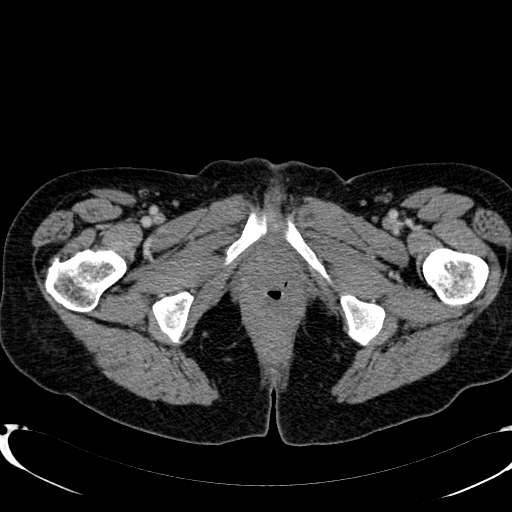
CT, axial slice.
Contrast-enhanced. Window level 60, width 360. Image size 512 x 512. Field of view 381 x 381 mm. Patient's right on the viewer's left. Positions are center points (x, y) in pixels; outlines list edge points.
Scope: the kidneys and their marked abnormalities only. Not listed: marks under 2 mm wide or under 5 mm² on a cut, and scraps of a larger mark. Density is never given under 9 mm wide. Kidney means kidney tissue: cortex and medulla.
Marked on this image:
The slice lies below the level of the kidneys, by roughly 20 cm; no kidney tissue is cut.